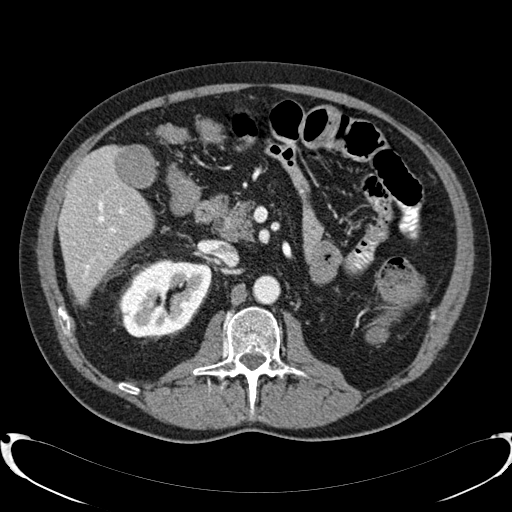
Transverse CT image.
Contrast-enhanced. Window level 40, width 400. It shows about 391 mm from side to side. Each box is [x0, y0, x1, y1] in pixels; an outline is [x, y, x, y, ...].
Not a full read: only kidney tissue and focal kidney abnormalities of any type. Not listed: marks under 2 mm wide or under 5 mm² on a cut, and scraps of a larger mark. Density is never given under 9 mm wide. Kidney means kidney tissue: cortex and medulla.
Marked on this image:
Right kidney tissue: outline [161, 262, 184, 262, 190, 264, 206, 265, 210, 268, 212, 275, 210, 288, 208, 289, 206, 297, 200, 303, 199, 308, 192, 315, 189, 323, 181, 330, 175, 331, 174, 333, 170, 334, 157, 335, 156, 337, 135, 337, 124, 326, 123, 316, 128, 316, 129, 314, 122, 312, 123, 296, 126, 294, 128, 288, 134, 282, 137, 275, 146, 270, 147, 268]. There is no left kidney.
| Finding | Site and notes | Size | Density | Location |
|---|---|---|---|---|
| lesion, right kidney | lateral part | 6 mm | - | [120, 312, 130, 317] |